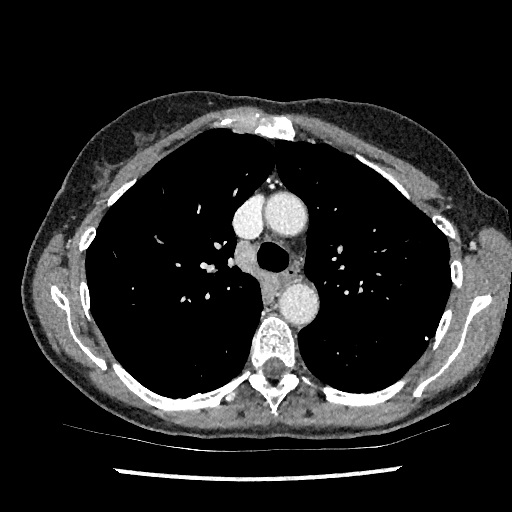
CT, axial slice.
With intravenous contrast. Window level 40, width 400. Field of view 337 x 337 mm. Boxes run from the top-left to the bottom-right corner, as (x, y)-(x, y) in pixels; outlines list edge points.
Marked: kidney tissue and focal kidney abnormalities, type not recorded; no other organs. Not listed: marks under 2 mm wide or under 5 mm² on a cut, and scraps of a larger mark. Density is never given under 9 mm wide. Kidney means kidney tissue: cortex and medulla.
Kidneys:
This slice is roughly 18 cm above the level of the kidneys and shows no kidney.